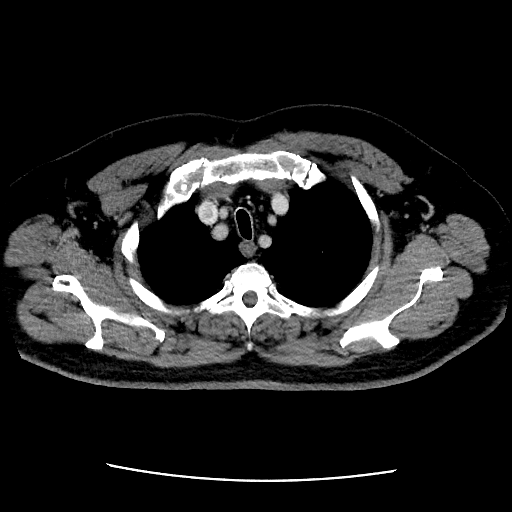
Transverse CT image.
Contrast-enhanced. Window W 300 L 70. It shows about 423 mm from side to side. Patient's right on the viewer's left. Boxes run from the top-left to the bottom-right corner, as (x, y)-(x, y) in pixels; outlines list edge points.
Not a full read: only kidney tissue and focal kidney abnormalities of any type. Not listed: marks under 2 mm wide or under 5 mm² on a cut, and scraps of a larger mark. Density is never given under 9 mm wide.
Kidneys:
No kidney is on this slice, which lies roughly 24 cm above the level of the kidneys.